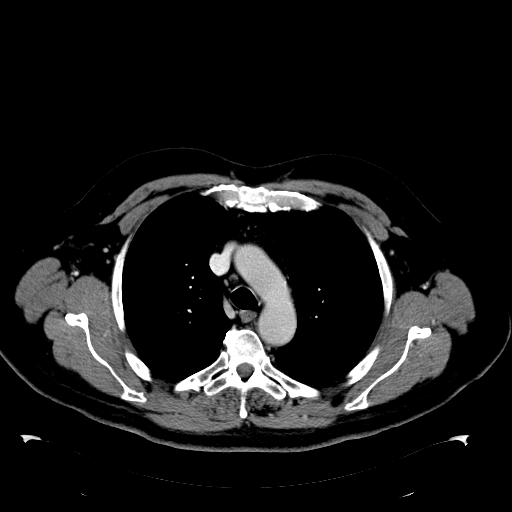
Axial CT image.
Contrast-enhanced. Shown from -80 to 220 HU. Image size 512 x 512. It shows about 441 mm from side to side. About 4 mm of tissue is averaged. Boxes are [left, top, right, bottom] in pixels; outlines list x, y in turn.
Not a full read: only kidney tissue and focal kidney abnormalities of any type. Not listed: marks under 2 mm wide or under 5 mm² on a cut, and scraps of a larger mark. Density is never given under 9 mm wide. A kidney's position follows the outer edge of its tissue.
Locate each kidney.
No kidney is on this slice, which lies about 18 cm above the level of the kidneys.
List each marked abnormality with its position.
None.